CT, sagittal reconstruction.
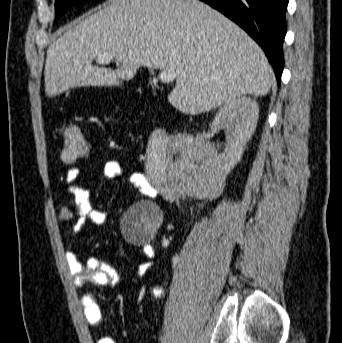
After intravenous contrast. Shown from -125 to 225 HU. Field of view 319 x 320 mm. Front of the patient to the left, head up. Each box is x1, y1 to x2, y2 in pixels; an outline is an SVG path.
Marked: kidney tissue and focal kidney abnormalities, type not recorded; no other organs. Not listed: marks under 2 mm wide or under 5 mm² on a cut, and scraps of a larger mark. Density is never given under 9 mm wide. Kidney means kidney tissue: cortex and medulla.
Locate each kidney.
Right kidney tissue: outline M236 97H249L257 103L258 121L253 131V134L245 145L244 153L236 162L235 165L224 175L216 155L223 160L224 159L223 150L228 138L226 133L222 130H213V121L218 111L226 103Z.
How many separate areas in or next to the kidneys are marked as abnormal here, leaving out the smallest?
One.
66 mm abnormality of the right kidney, anterior part, outline M199 132L206 133L205 134L208 137L209 144L215 151L220 161L225 176V182L221 189V192L217 196H211L209 198H203L201 200H197L195 198H190V196L186 193H181L185 192L186 191L180 190L178 187L182 184L174 179L176 175L175 171L178 169V164L175 161H173L180 159L184 155L182 153H177L179 151L178 150L174 151L170 143L173 142L174 138L189 137L191 134L196 136Z; attenuation near 65 HU, similar to the adjacent parenchyma (60 HU).